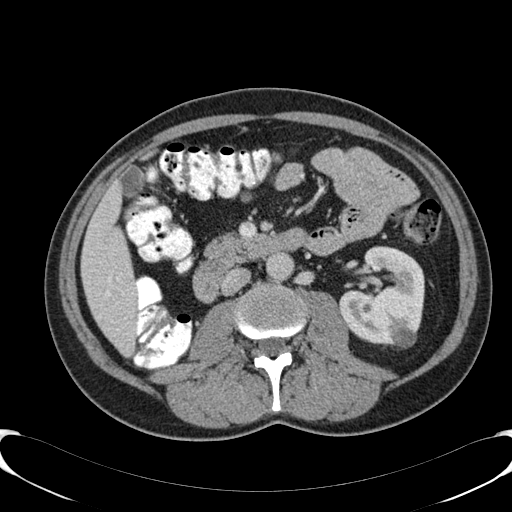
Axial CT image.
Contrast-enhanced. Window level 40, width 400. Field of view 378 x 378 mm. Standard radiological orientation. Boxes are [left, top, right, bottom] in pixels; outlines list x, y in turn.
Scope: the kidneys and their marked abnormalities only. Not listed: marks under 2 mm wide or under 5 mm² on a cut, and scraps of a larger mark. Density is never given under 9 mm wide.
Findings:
The right kidney is absent. Left kidney tissue: outline [375, 247, 388, 247, 406, 253, 420, 266, 424, 277, 424, 303, 421, 314, 421, 322, 417, 330, 417, 333, 406, 326, 401, 326, 394, 332, 394, 334, 391, 337, 393, 341, 391, 345, 373, 343, 359, 337, 349, 329, 340, 309, 341, 297, 350, 290, 357, 291, 374, 299, 380, 296, 383, 291, 387, 288, 394, 285, 395, 281, 387, 272, 373, 272, 368, 266, 366, 262, 366, 253, 370, 249]; the slice crosses its middle third.
Focal lesion of the left kidney, posterior part, 1.9 x 1.7 cm, outline [400, 326, 407, 326, 416, 333, 416, 341, 409, 348, 403, 348, 399, 345, 397, 344, 393, 345, 392, 344, 393, 341, 391, 336, 394, 333, 394, 331]; mean about 25 HU, lower than the kidney tissue beside it (about 125 HU).